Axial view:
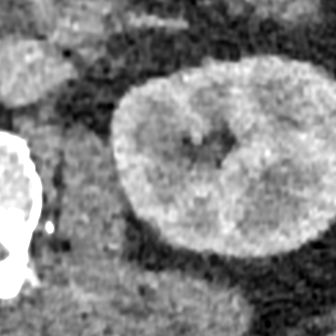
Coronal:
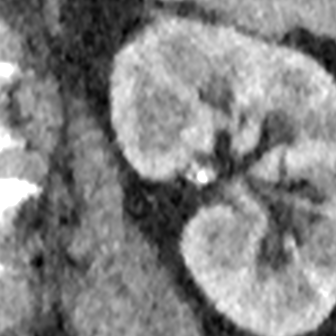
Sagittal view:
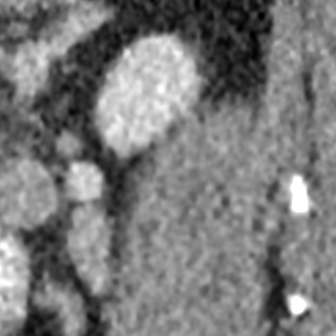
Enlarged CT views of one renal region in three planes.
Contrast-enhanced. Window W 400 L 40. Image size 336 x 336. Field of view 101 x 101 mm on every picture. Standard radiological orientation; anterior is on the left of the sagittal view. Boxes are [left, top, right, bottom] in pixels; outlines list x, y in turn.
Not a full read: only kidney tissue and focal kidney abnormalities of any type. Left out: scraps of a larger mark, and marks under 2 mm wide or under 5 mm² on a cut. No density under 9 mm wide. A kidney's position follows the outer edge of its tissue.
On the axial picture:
The left renal parenchyma is at [107, 53, 335, 261].
No focal abnormality is marked in the left kidney on this image.
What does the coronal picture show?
Left kidney tissue: [107, 13, 335, 335] (partly outside the picture).
No focal lesion is recorded in the left kidney on this cut.
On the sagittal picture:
The left renal parenchyma is at [94, 35, 201, 151].
The left kidney shows no marked focal lesion here.